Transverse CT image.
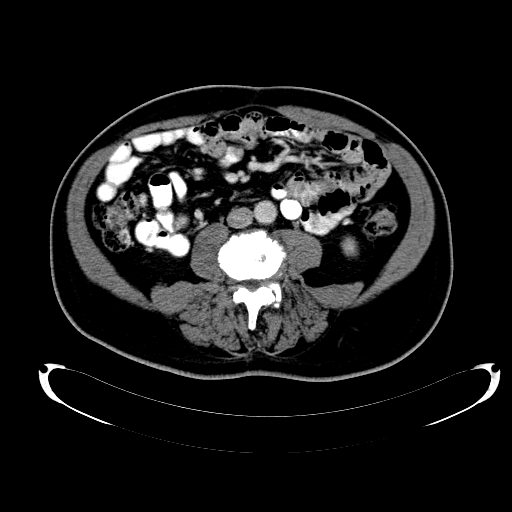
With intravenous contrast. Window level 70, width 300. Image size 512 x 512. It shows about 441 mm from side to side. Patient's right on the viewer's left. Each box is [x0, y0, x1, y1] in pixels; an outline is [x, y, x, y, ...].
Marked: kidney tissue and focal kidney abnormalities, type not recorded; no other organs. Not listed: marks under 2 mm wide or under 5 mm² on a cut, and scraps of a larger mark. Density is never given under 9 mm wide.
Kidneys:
No right kidney on this image. The left renal parenchyma is at [340, 235, 360, 259], at the level of its lower pole.
No focal abnormality is marked in the left kidney on this image.